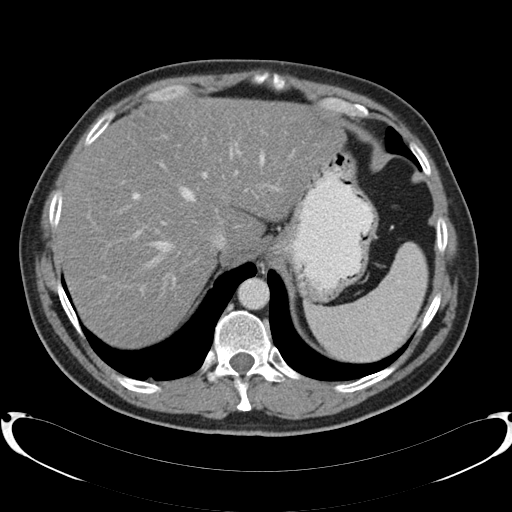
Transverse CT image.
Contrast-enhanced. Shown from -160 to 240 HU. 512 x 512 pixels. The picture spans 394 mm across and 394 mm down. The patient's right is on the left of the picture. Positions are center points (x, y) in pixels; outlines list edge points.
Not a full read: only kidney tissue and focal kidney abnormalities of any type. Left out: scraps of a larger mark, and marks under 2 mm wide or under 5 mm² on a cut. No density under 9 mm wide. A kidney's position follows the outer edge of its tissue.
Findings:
This slice is roughly 3 cm above the level of the kidneys and shows no kidney.